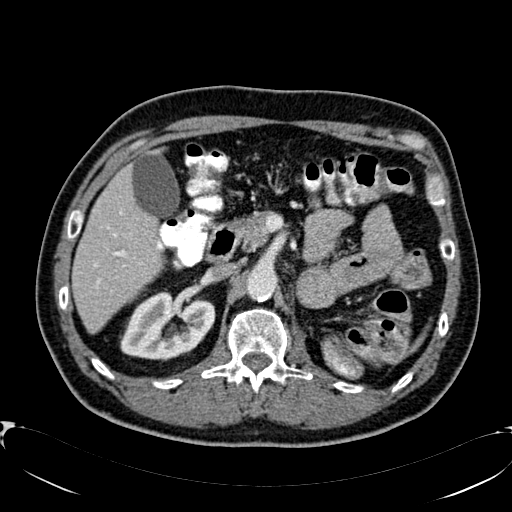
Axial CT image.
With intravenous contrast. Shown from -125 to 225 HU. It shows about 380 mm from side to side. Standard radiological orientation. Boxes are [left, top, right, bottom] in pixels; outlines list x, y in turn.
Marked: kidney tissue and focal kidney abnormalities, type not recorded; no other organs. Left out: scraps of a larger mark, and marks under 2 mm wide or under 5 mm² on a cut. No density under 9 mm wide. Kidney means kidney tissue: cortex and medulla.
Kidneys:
The right renal parenchyma is at [120, 291, 217, 361]. The left renal fossa holds no kidney.
No focal abnormality is marked in the right kidney on this image.